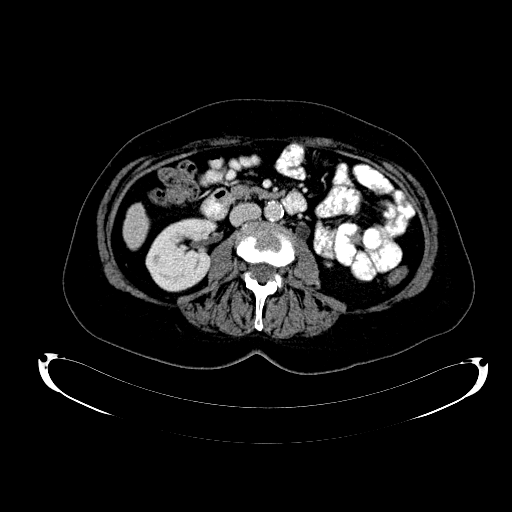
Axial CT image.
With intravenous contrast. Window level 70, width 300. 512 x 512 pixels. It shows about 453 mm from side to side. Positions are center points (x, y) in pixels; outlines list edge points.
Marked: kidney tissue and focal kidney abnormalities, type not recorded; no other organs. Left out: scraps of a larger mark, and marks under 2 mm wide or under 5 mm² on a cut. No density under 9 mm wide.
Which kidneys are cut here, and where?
Right kidney tissue: outline (185, 219) (207, 220) (212, 224) (216, 225) (216, 229) (215, 231) (209, 234) (200, 234) (192, 235) (192, 237) (185, 237) (177, 245) (177, 247) (181, 250) (184, 250) (186, 253) (190, 251) (205, 252) (209, 258) (209, 268) (206, 275) (197, 284) (184, 290) (178, 290) (177, 292) (173, 292) (172, 290) (166, 290) (160, 287) (156, 283) (146, 267) (146, 256) (156, 237) (166, 227) (181, 222), at the level of its interpolar region. No left kidney on this image.
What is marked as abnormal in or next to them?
No focal lesion is recorded in the right kidney on this cut.